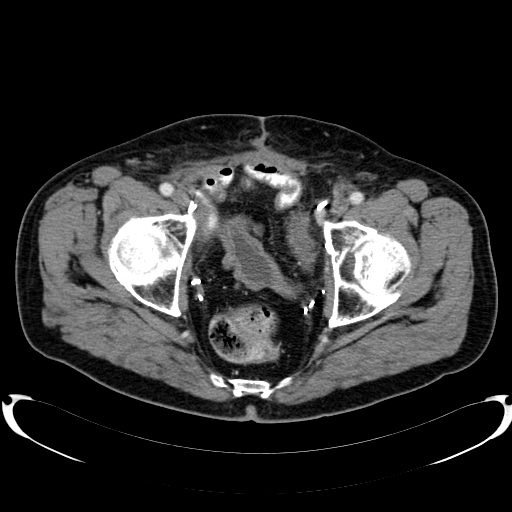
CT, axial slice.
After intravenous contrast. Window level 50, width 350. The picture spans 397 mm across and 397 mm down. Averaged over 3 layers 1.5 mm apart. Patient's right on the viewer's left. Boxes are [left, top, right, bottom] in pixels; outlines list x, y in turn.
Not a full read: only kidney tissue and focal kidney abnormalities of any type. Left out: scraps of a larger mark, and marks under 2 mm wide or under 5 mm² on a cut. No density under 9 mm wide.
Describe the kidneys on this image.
No kidney is on this slice, which lies about 15 cm below the level of the kidneys.